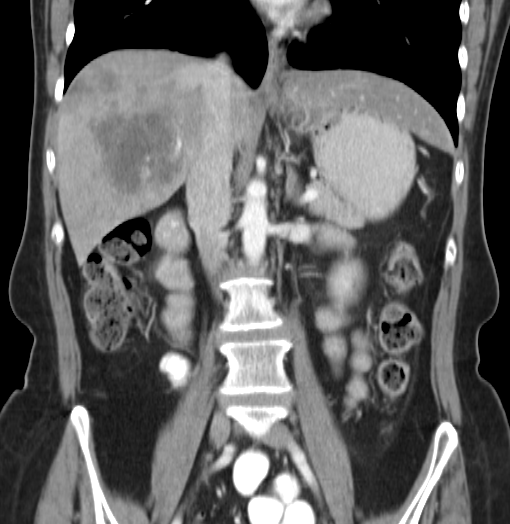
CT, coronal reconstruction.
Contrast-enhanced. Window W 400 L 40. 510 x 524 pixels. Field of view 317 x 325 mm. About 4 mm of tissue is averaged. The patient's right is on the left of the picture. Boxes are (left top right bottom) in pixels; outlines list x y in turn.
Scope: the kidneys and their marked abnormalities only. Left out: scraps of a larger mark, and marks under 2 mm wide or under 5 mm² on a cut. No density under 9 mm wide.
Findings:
The right kidney is not seen on this cut. Left kidney tissue: (327 259 365 306).
The left kidney shows no marked abnormality here.